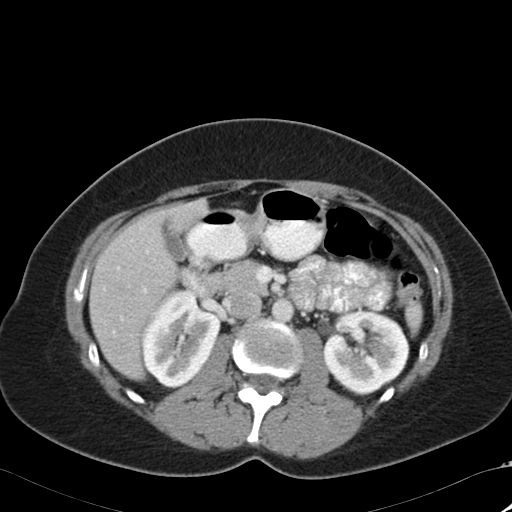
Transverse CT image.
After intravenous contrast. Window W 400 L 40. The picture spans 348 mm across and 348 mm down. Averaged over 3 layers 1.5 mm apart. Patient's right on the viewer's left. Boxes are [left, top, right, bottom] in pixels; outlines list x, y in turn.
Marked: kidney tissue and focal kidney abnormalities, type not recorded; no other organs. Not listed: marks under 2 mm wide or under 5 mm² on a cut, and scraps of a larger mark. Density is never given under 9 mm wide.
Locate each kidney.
Right kidney tissue: outline [179, 292, 193, 293, 198, 304, 198, 308, 203, 312, 208, 312, 215, 315, 219, 320, 220, 330, 216, 337, 212, 351, 201, 370, 184, 385, 180, 387, 167, 387, 160, 383, 156, 378, 151, 375, 145, 365, 144, 335, 153, 315, 167, 299], at the level of its upper pole. Left kidney tissue: outline [353, 313, 375, 313, 390, 319, 402, 329, 409, 346, 409, 356, 407, 362, 400, 373, 394, 379, 369, 394, 357, 394, 346, 388, 330, 371, 325, 360, 325, 345, 333, 336, 344, 337, 342, 339, 346, 342, 346, 347, 349, 350, 358, 350, 367, 357, 373, 356, 374, 351, 371, 345, 371, 340, 373, 336, 376, 334, 375, 333, 365, 328, 337, 329, 337, 325, 342, 318].
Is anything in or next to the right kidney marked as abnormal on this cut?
No. The right kidney shows no marked lesion here.
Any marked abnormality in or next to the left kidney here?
No. No lesion is recorded in the left kidney on this cut.